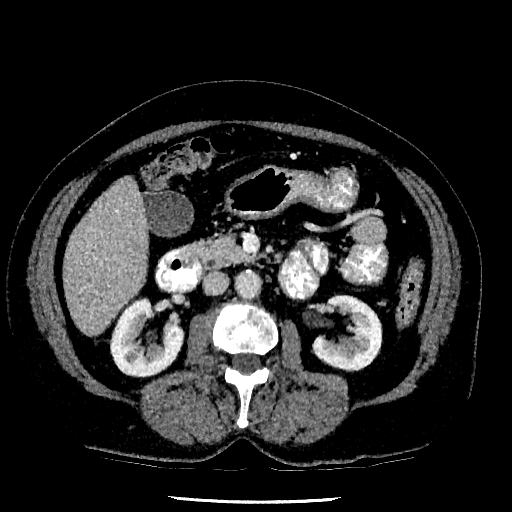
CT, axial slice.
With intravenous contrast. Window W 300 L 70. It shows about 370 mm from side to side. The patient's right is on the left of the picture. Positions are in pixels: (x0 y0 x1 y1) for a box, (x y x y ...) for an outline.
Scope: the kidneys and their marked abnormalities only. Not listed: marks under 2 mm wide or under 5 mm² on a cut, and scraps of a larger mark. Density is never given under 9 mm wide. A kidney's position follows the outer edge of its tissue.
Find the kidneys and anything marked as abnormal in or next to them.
Right kidney tissue: (109 297 185 378). The left renal parenchyma is at (312 294 384 372), cut through its middle third.
No focal lesion is recorded in either kidney on this cut.